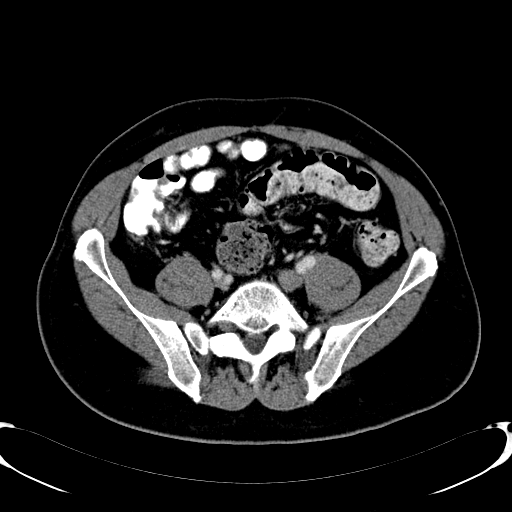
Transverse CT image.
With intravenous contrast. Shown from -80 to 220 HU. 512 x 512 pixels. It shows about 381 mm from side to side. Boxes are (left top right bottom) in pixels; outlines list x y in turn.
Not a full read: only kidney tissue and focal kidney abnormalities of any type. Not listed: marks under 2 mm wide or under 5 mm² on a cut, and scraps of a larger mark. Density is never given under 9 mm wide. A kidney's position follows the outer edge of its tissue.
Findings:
This slice is about 8 cm below the level of the kidneys and shows no kidney.